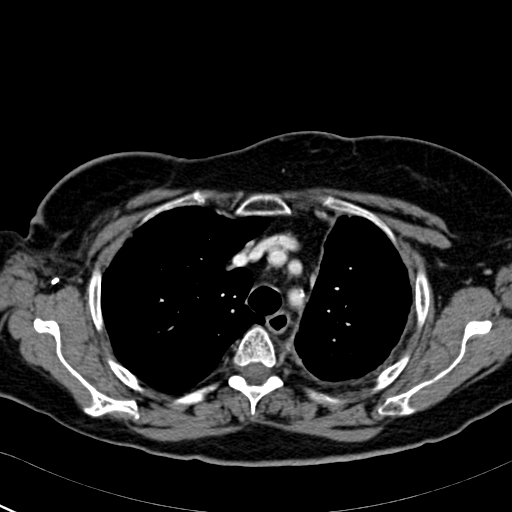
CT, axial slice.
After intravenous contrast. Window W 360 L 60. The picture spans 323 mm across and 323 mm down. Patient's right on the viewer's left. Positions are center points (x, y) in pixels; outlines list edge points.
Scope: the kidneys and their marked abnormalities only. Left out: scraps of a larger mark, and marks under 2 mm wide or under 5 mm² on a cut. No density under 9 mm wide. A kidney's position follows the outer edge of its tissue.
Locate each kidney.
The slice lies above the level of the kidneys, by roughly 20 cm; no kidney tissue is cut.
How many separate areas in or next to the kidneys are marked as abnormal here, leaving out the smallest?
None.